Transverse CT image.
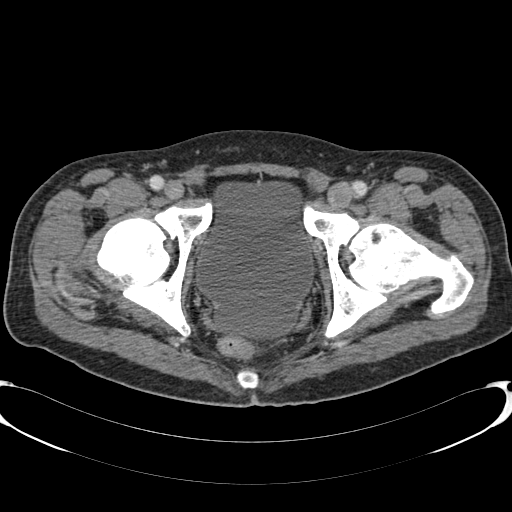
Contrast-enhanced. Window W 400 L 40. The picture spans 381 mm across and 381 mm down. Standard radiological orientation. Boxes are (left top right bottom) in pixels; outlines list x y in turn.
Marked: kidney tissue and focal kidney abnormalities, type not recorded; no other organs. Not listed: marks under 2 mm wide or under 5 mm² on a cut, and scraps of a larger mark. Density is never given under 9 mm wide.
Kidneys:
This slice is about 19 cm below the level of the kidneys and shows no kidney.